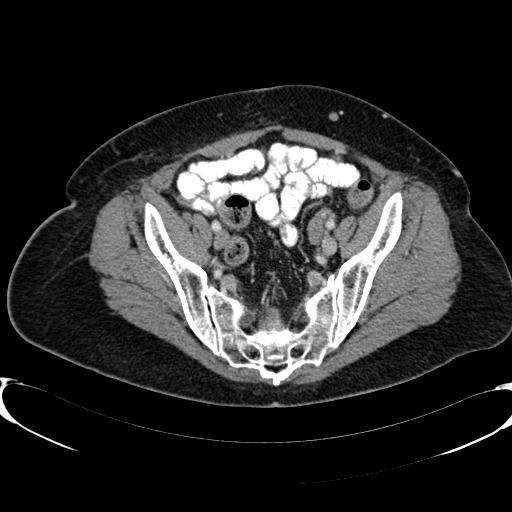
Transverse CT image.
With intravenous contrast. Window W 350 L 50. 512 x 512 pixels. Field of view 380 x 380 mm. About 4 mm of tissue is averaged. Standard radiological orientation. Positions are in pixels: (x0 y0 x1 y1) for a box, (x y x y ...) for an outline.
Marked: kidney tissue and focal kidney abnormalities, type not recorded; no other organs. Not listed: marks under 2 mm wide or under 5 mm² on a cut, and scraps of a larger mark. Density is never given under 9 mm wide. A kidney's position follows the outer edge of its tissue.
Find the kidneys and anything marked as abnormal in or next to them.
No kidney is on this slice, which lies roughly 10 cm below the level of the kidneys.